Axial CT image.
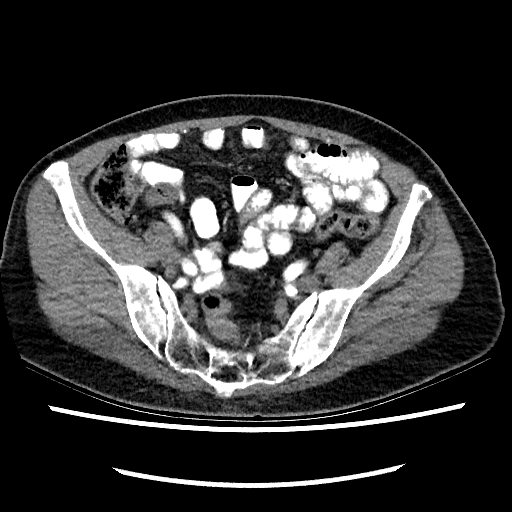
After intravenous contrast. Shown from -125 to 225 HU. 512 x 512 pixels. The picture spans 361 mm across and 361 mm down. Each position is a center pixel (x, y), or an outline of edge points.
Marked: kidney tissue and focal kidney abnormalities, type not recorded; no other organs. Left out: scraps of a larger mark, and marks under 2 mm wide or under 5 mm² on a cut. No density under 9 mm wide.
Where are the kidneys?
The slice lies below the level of the kidneys, by about 6 cm; no kidney tissue is cut.
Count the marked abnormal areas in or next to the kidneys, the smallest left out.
None.